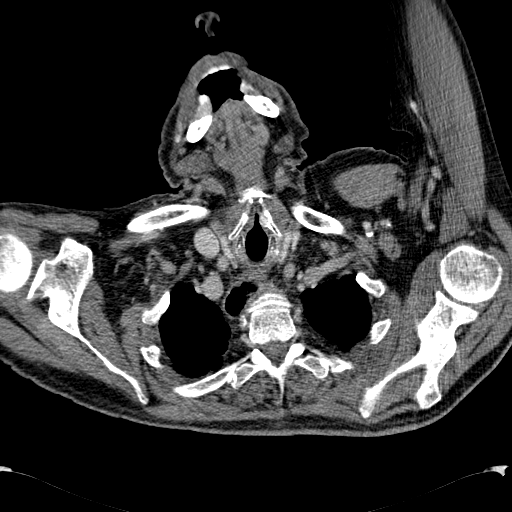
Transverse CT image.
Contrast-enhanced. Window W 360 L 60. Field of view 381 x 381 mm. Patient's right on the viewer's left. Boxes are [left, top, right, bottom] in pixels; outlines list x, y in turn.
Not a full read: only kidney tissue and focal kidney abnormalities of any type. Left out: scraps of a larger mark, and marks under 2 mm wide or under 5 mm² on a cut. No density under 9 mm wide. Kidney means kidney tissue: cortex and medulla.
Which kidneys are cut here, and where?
No kidney is on this slice, which lies roughly 24 cm above the level of the kidneys.
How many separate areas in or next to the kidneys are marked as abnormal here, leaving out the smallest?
None.